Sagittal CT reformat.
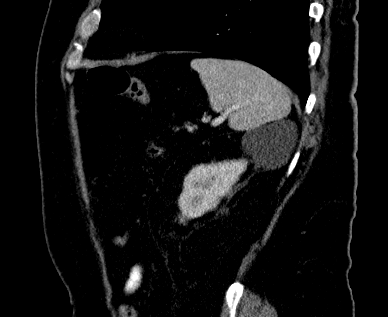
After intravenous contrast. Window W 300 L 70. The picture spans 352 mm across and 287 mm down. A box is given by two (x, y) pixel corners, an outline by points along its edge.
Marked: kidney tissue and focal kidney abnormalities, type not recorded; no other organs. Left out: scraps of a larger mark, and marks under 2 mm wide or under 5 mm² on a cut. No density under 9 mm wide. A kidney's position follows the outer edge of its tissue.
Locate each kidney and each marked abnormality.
Left kidney tissue: outline (241, 158) (246, 160) (246, 168) (229, 193) (220, 199) (215, 209) (208, 211) (197, 218) (182, 223) (180, 221) (182, 213) (180, 211) (179, 201) (185, 176) (187, 173) (192, 168) (203, 164).
[{"finding": "focal lesion", "kidney": "left", "site": "posterior part", "size": "5.3 x 4.3 cm", "density": "average density 0 HU, near water density", "notes": "on this cut it lies apart from the kidney tissue, which it reaches on other slices", "location": "outline (278, 119) (291, 120) (296, 124) (297, 130) (295, 146) (290, 154) (288, 161) (284, 165) (277, 169) (264, 170) (261, 167) (256, 166) (252, 157) (243, 150) (242, 140) (247, 130) (258, 127) (266, 122)"}]